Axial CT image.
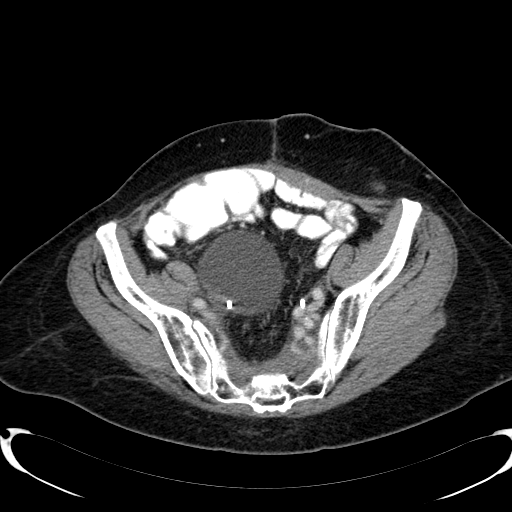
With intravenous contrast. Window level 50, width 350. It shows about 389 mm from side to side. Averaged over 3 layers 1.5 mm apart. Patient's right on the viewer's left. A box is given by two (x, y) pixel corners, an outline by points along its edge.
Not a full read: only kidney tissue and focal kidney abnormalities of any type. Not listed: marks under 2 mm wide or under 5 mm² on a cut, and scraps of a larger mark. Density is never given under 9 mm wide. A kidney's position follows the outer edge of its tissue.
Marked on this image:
No kidney is on this slice, which lies about 11 cm below the level of the kidneys.